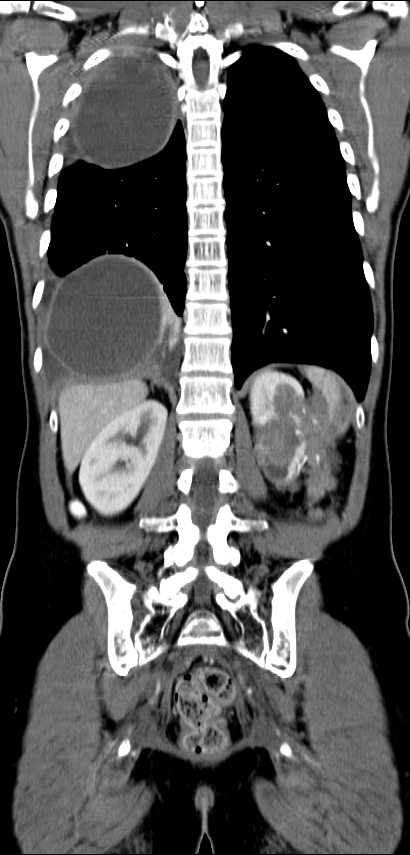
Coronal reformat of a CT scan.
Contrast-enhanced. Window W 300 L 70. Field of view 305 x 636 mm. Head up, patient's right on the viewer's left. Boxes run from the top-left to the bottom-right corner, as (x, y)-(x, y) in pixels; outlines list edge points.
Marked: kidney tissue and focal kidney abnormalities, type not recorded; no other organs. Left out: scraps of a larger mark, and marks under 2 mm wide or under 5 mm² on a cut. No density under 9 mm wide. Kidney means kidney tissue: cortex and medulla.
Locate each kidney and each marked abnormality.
Right kidney tissue: outline (148, 400) (158, 401) (167, 410) (165, 430) (156, 452) (154, 463) (146, 477) (144, 484) (131, 502) (124, 509) (118, 512) (105, 514) (93, 507) (87, 500) (86, 495) (82, 490) (79, 480) (82, 462) (95, 436) (98, 435) (109, 423) (121, 414) (137, 407). Left kidney tissue: in two parts, outline (263, 372) (280, 372) (290, 377) (293, 377) (302, 387) (304, 397) (298, 397) (288, 405) (277, 405) (275, 407) (276, 419) (270, 420) (263, 425) (254, 426) (251, 416) (251, 390) (256, 378) and outline (297, 431) (304, 431) (305, 432) (304, 434) (307, 436) (307, 440) (304, 445) (303, 452) (298, 462) (296, 476) (287, 488) (284, 491) (280, 491) (277, 487) (277, 484) (280, 483) (288, 473) (288, 464) (295, 458) (294, 455) (296, 454) (296, 453) (294, 451) (300, 443) (300, 441) (298, 439) (299, 436) (296, 433).
88 by 74 mm focal lesion of the left kidney, outline (314, 391) (321, 391) (326, 396) (325, 400) (328, 404) (328, 413) (332, 416) (335, 415) (334, 410) (337, 409) (341, 404) (348, 403) (350, 401) (345, 397) (342, 397) (343, 394) (341, 392) (351, 393) (352, 395) (348, 395) (346, 396) (352, 397) (355, 403) (352, 405) (354, 407) (353, 411) (351, 413) (346, 414) (350, 416) (349, 425) (347, 427) (346, 432) (340, 435) (337, 438) (337, 441) (331, 443) (331, 449) (328, 451) (328, 455) (324, 459) (325, 461) (329, 462) (327, 464) (329, 466) (328, 474) (333, 477) (336, 486) (334, 486) (330, 490) (322, 494) (319, 498) (317, 498) (315, 504) (308, 504) (307, 497) (305, 495) (307, 492) (303, 488) (298, 486) (304, 486) (306, 484) (306, 478) (308, 476) (307, 468) (309, 465) (305, 459) (307, 455) (306, 450) (308, 448) (308, 445) (306, 442) (308, 438) (304, 435) (305, 433) (302, 431) (298, 431) (296, 433) (299, 435) (298, 438) (300, 440) (300, 445) (295, 450) (295, 459) (289, 464) (288, 474) (285, 477) (285, 479) (281, 483) (275, 484) (268, 479) (263, 470) (258, 465) (258, 461) (256, 459) (257, 457) (254, 451) (254, 442) (256, 440) (254, 427) (262, 425) (268, 420) (274, 419) (276, 417) (275, 405) (287, 405) (289, 402) (293, 401) (300, 396) (305, 401) (310, 401); attenuation near 65 HU, lower than the kidney tissue beside it (about 120 HU).
No focal abnormality is marked in the right kidney on this image.